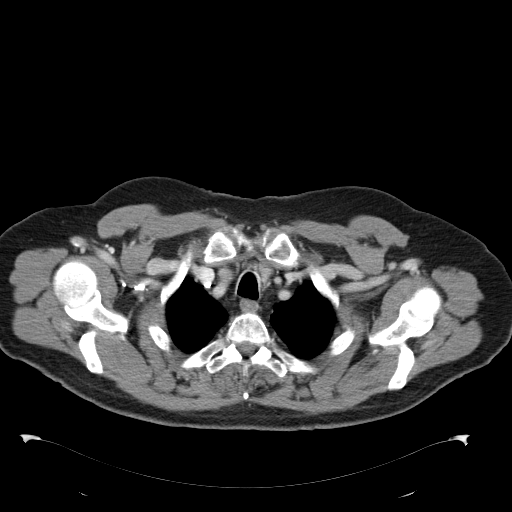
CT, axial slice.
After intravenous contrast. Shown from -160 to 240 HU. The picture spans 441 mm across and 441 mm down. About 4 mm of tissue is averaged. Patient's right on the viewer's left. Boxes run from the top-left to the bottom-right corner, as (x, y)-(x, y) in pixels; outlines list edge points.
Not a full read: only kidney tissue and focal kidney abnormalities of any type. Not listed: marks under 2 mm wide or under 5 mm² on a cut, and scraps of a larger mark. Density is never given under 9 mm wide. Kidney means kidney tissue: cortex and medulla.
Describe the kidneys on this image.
This slice is roughly 22 cm above the level of the kidneys and shows no kidney.